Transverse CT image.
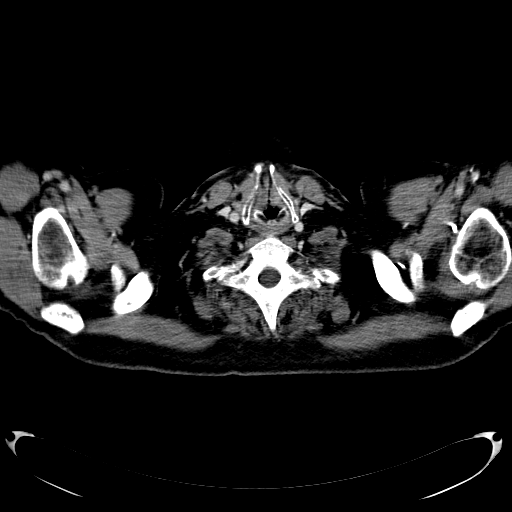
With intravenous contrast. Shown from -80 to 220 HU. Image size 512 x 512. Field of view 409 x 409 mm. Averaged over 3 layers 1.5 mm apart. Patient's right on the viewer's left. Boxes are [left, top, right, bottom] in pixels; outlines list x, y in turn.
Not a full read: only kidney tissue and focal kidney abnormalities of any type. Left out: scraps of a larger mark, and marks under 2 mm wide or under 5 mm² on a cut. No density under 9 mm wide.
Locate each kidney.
The slice lies above the level of the kidneys, by about 27 cm; no kidney tissue is cut.
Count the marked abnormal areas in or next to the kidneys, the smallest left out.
None.